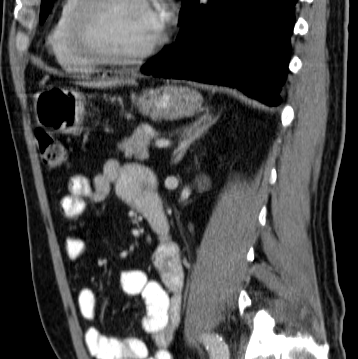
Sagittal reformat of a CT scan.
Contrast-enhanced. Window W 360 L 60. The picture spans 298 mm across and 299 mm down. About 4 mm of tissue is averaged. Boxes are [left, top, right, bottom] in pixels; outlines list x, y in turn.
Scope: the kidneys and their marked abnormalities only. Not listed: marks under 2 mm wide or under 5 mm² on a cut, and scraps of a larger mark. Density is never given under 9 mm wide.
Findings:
On the left, this cut meets only the abnormality; it joins the kidney tissue on other slices.
| Finding | Site and notes | Size | Density | Location |
|---|---|---|---|---|
| abnormality, left kidney | - | 16 mm | - | [192, 172, 212, 193] |